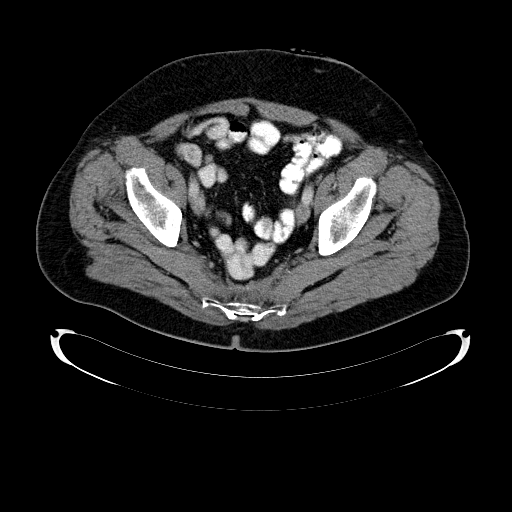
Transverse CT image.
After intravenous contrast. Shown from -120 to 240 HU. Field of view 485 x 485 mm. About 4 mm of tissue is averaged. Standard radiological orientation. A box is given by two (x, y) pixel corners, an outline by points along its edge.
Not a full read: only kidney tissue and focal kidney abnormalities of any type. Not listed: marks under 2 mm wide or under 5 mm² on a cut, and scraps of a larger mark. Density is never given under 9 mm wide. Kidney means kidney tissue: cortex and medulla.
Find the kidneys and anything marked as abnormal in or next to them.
This slice is about 12 cm below the level of the kidneys and shows no kidney.